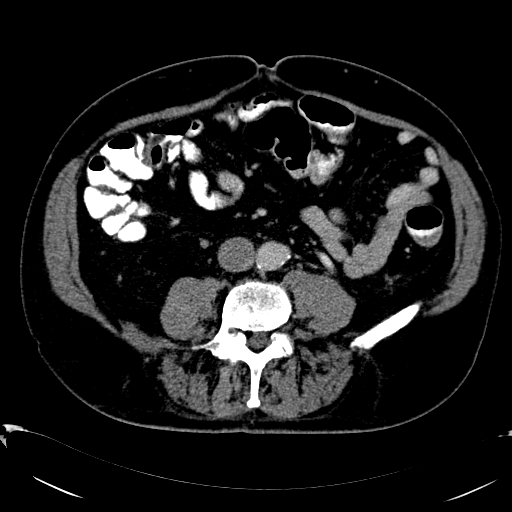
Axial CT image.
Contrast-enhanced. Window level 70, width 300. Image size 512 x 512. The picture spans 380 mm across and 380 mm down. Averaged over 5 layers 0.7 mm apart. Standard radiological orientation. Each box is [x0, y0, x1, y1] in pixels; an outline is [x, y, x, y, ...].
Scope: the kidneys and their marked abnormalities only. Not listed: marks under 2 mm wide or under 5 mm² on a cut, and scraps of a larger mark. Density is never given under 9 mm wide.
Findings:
No kidney is on this slice, which lies about 3 cm below the level of the kidney.